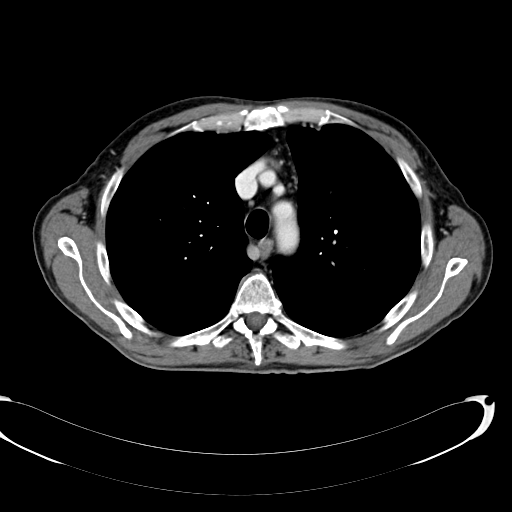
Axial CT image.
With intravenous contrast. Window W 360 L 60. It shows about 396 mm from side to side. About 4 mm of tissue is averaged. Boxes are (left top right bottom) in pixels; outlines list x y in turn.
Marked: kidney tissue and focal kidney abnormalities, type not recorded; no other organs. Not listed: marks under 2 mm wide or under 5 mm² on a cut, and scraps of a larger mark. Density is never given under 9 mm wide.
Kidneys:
The slice lies above the level of the kidney, by about 19 cm; no kidney tissue is cut.